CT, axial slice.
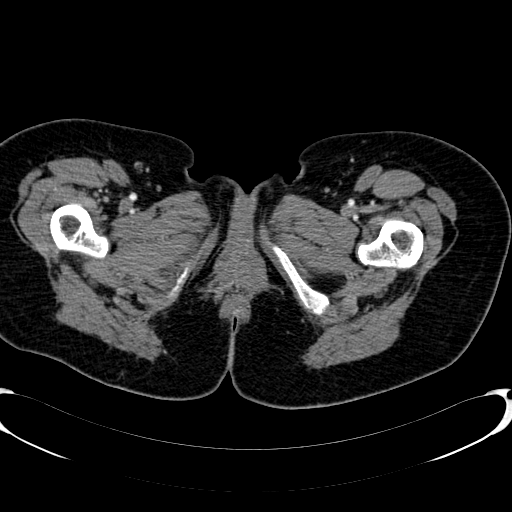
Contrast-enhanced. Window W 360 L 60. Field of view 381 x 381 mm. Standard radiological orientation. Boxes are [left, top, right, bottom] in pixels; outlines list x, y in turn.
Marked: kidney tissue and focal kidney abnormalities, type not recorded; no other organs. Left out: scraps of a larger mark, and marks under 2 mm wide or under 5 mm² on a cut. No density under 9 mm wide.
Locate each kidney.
No kidney is on this slice, which lies roughly 22 cm below the level of the kidneys.
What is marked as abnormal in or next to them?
None.